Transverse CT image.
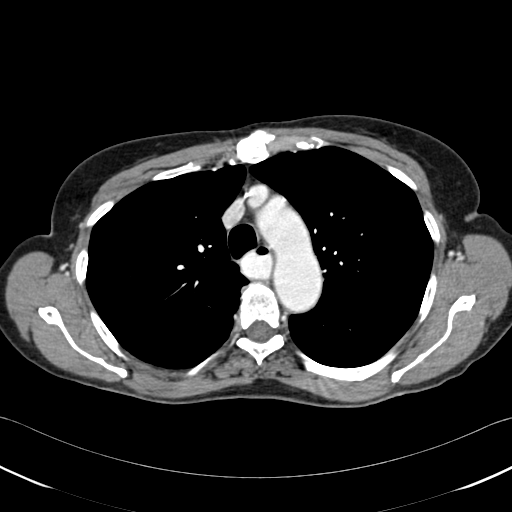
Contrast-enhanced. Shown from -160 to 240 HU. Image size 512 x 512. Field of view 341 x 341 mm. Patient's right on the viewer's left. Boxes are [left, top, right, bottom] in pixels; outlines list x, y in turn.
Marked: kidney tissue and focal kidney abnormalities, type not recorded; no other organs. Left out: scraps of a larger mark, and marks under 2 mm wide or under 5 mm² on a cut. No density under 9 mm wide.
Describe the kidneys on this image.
No kidney is on this slice, which lies roughly 16 cm above the level of the kidneys.